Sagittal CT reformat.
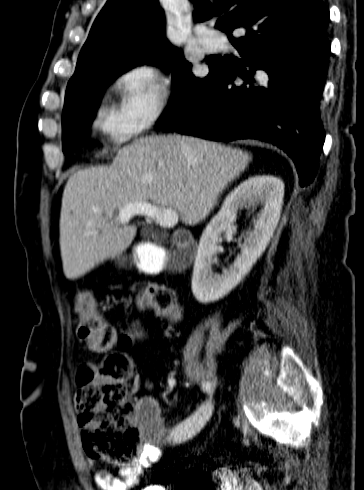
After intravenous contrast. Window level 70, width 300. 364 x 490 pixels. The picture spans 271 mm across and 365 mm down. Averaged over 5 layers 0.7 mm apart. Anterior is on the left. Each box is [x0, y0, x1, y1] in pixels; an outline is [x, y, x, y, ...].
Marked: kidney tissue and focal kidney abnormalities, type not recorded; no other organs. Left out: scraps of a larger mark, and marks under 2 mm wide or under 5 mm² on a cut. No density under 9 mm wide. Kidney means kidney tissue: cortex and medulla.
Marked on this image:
Right kidney tissue: [189, 173, 286, 305].
No abnormality is recorded in the right kidney on this cut.